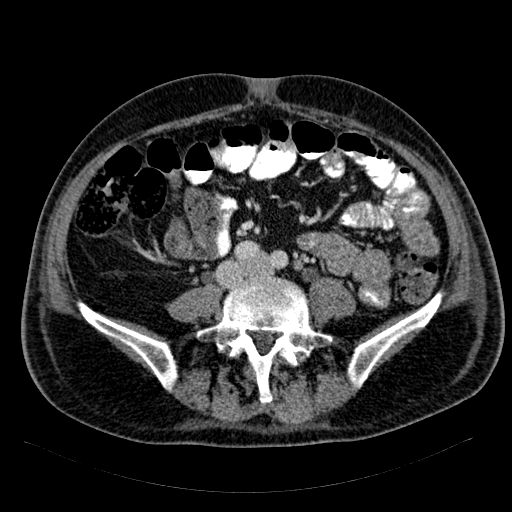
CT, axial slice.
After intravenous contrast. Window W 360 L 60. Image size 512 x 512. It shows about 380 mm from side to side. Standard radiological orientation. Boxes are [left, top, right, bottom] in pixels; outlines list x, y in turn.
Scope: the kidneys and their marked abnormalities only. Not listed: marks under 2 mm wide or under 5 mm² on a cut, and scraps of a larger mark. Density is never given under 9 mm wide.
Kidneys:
The slice lies below the level of the kidneys, by less than 3 cm; no kidney tissue is cut.